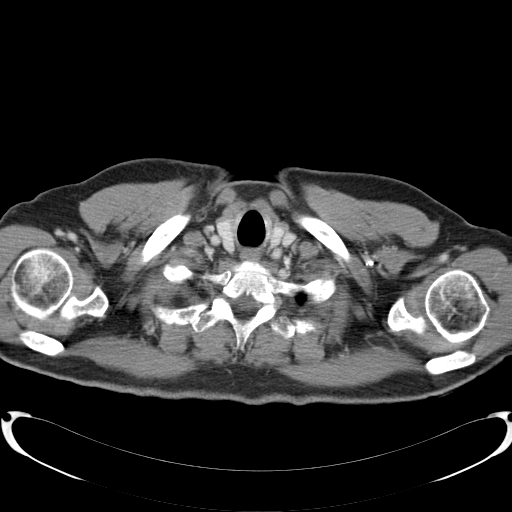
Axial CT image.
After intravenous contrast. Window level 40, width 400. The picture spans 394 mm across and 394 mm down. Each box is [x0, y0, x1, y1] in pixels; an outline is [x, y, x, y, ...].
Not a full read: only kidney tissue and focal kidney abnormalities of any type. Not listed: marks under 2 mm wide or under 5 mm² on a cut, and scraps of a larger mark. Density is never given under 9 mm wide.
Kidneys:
No kidney is on this slice, which lies roughly 26 cm above the level of the kidneys.